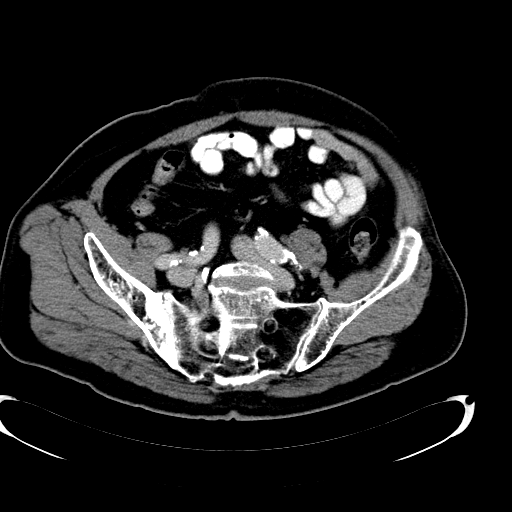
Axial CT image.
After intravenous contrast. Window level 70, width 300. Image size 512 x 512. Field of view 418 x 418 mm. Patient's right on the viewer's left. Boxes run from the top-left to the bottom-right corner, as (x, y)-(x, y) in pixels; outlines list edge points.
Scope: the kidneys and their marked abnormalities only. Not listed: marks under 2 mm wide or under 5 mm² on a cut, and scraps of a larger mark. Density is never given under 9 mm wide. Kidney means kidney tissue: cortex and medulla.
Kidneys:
No kidney is on this slice, which lies about 8 cm below the level of the kidneys.